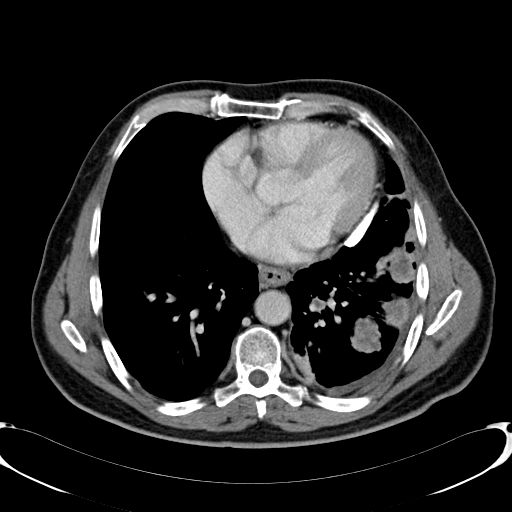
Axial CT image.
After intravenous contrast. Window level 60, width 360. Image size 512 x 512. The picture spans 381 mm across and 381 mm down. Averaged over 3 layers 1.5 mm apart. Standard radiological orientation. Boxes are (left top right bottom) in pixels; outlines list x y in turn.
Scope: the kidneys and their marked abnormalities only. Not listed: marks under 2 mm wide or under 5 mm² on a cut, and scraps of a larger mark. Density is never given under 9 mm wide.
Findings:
No kidney is on this slice, which lies about 11 cm above the level of the kidneys.